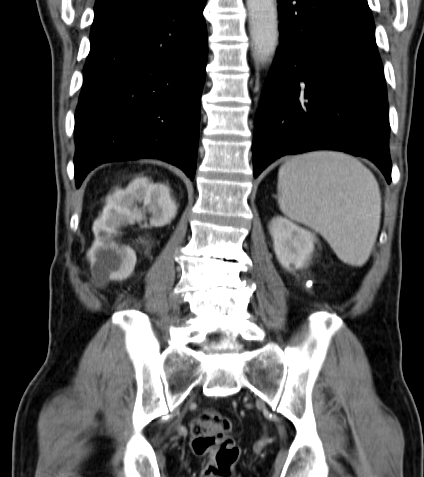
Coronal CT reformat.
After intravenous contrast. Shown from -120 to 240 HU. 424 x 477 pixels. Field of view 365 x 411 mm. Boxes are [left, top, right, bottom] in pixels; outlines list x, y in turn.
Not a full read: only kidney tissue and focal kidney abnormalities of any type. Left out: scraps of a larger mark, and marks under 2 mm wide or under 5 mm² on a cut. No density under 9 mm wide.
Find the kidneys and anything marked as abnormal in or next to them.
Right kidney tissue: outline [138, 173, 143, 173, 157, 183, 168, 184, 174, 190, 177, 203, 177, 212, 169, 224, 163, 226, 146, 226, 150, 223, 151, 216, 145, 210, 143, 205, 139, 202, 137, 202, 131, 207, 132, 209, 142, 211, 144, 216, 130, 226, 120, 227, 114, 235, 114, 238, 111, 240, 116, 244, 125, 244, 135, 252, 136, 261, 134, 269, 132, 273, 127, 277, 111, 282, 109, 280, 110, 275, 112, 272, 115, 272, 117, 270, 123, 261, 114, 250, 110, 248, 100, 248, 96, 253, 95, 262, 92, 265, 89, 264, 88, 251, 94, 237, 93, 224, 105, 204, 110, 191, 114, 188, 125, 185, 132, 179, 134, 174]. Left kidney tissue: outline [276, 215, 285, 216, 294, 223, 315, 232, 313, 239, 315, 249, 312, 254, 309, 266, 304, 270, 296, 271, 296, 266, 293, 263, 291, 263, 289, 265, 289, 266, 293, 271, 279, 264, 272, 249, 272, 242, 267, 233, 268, 223].
The right kidney has an abnormality of 36 mm, lateral part, at [88, 246, 124, 289]; average density 10 HU, close to water in density. Right renal abnormality, at [97, 230, 108, 239]; seen only at its margin on this cut. Right renal abnormality, at [100, 197, 104, 203]; seen only at its margin on this cut. Abnormality of the right kidney, lateral part, at [109, 209, 119, 215]. Abnormality of the left kidney, 7 mm, at [288, 262, 297, 269].